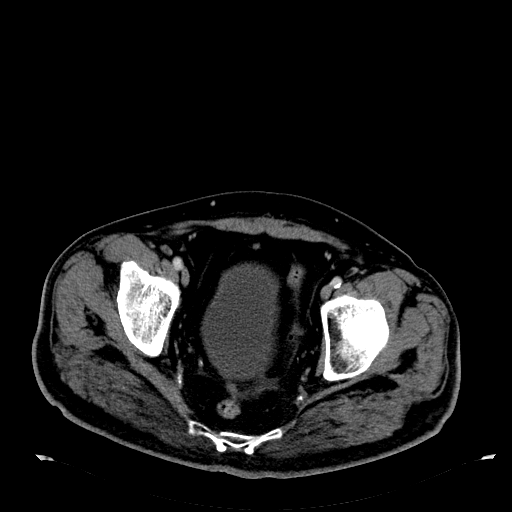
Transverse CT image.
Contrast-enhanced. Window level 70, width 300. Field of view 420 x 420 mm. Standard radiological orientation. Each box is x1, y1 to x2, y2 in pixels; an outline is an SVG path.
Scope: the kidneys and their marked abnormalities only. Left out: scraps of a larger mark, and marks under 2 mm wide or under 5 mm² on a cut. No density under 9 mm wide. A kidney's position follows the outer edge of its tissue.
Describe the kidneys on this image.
No kidney is on this slice, which lies about 16 cm below the level of the kidneys.